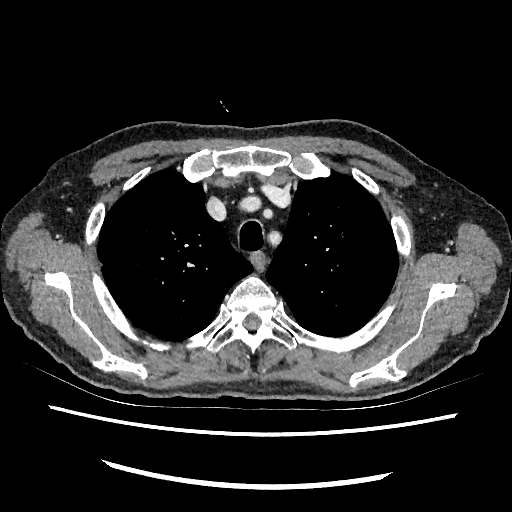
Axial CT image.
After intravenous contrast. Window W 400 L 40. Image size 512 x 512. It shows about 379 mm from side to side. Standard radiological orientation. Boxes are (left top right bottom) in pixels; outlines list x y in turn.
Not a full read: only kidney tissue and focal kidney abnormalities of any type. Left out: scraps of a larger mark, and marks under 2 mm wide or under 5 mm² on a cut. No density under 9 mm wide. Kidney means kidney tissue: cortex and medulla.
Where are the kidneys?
No kidney is on this slice, which lies about 23 cm above the level of the kidneys.
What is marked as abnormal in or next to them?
None.